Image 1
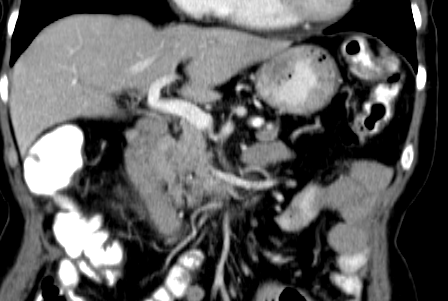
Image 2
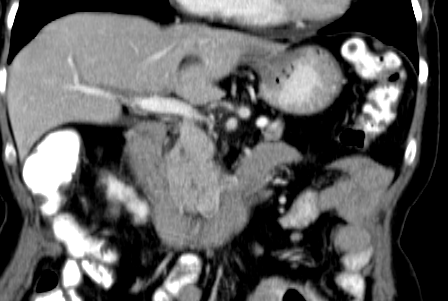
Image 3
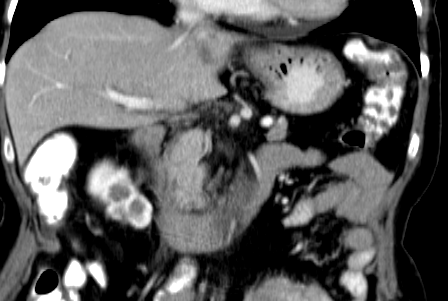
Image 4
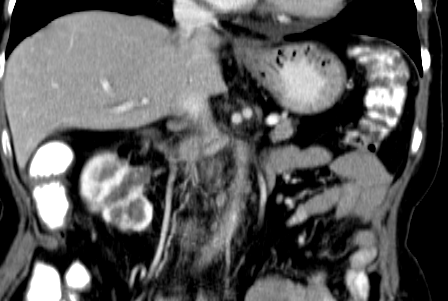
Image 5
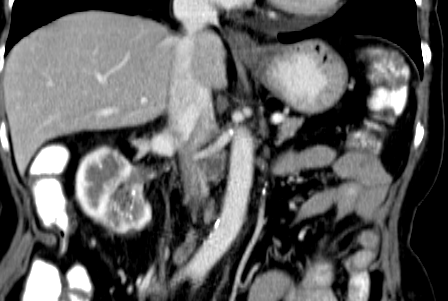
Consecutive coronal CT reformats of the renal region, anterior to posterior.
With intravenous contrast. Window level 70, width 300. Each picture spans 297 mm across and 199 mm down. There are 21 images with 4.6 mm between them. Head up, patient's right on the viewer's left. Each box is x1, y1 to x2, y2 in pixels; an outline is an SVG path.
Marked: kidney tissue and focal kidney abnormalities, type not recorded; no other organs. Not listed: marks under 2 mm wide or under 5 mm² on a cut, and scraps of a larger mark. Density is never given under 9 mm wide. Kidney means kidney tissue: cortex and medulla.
Right kidney: first seen on image 2. Image 5: right kidney x1=74 y1=145 x2=153 y2=235. Images 1 to 5: no abnormality recorded.
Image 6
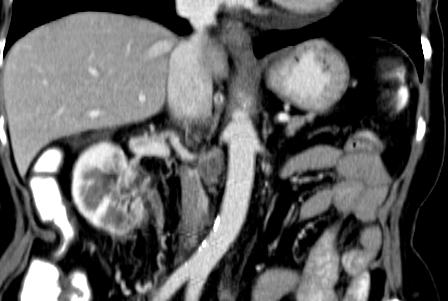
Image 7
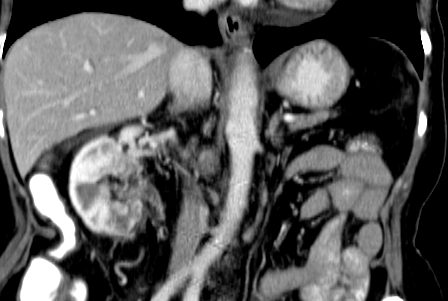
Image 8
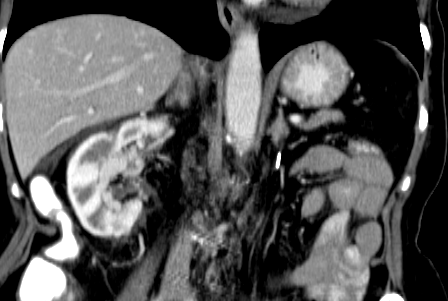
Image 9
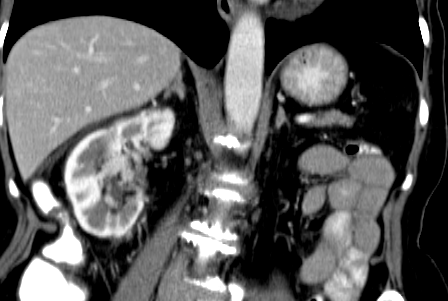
On image 9, right kidney x1=63 y1=106 x2=177 y2=242.
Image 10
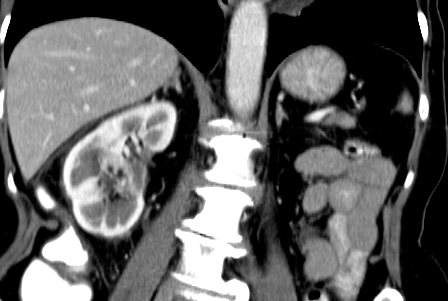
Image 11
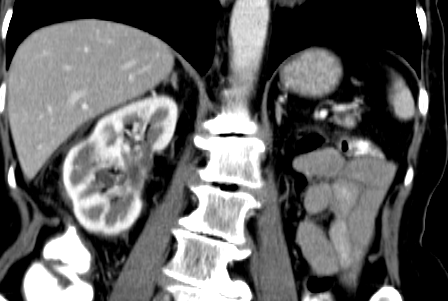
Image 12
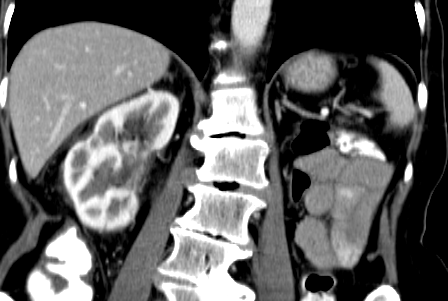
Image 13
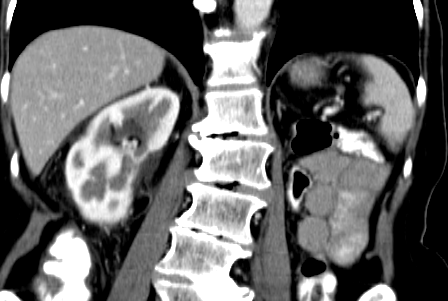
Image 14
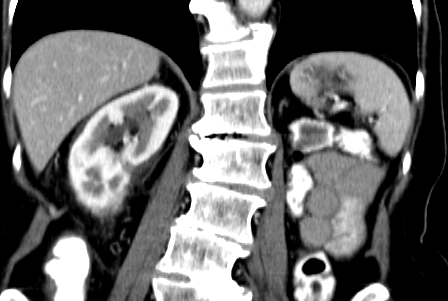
Image 13: right kidney x1=63 y1=84 x2=182 y2=226. Abnormality of the right kidney, medial middle third, 7 x 6 mm, seen on image 11, x1=141 y1=160 x2=153 y2=171. 8 x 6 mm abnormality of the right kidney, medial middle third, seen from image 10 to 11; on image 11 it is at x1=142 y1=148 x2=156 y2=160.
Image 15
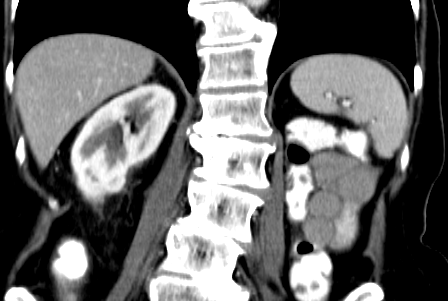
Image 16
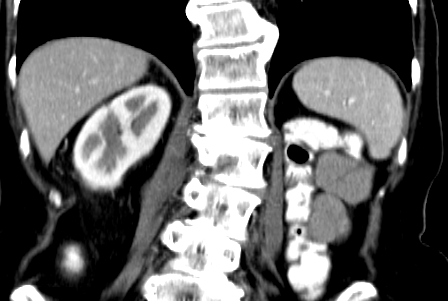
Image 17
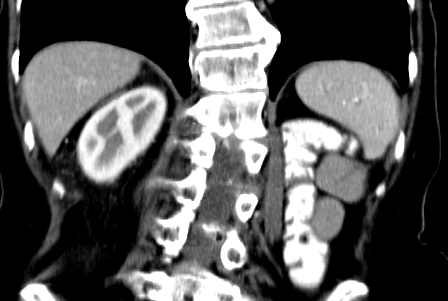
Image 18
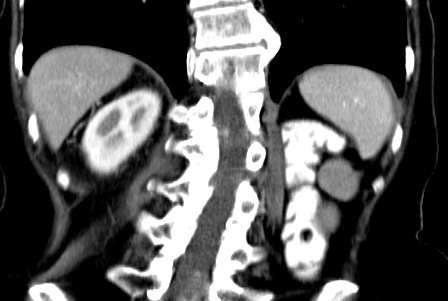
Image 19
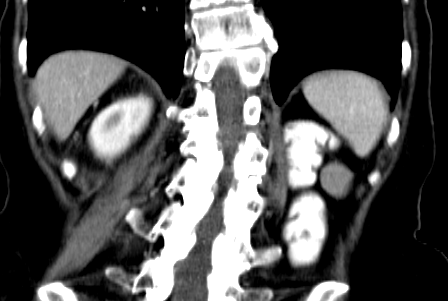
On image 15, right kidney x1=70 y1=82 x2=177 y2=203. Abnormality of the right kidney, lateral upper third, 6 x 4 mm, on image 16 at x1=101 y1=101 x2=113 y2=109.
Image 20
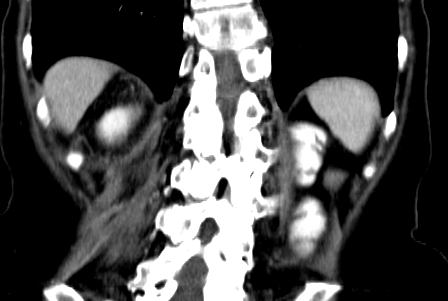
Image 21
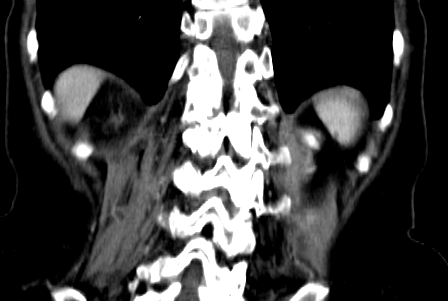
Image 20: right kidney x1=96 y1=106 x2=133 y2=143. Images 20 to 21: no abnormality recorded. Right kidney: last seen on image 20.
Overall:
Right kidney: about 11.5 cm long, about 210 mL of kidney tissue, three marked abnormalities.
The left kidney is absent.